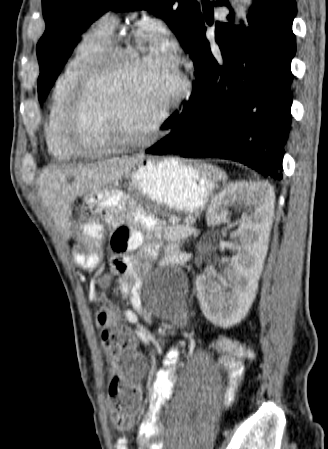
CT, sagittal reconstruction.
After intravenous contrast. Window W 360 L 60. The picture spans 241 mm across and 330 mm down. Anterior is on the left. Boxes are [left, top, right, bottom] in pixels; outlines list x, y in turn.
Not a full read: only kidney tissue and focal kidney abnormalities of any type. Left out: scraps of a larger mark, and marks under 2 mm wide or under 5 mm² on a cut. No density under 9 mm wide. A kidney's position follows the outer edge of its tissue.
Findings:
Left kidney tissue: outline [242, 180, 266, 180, 272, 186, 275, 194, 275, 211, 272, 222, 268, 250, 265, 257, 256, 297, 252, 304, 252, 307, 242, 321, 235, 327, 232, 329, 220, 329, 213, 325, 201, 312, 196, 291, 196, 279, 205, 271, 216, 271, 219, 273, 220, 272, 216, 270, 215, 266, 220, 262, 223, 257, 228, 257, 235, 246, 238, 224, 242, 217, 245, 208, 239, 205, 232, 207, 230, 223, 226, 223, 224, 225, 212, 225, 208, 222, 208, 206, 214, 196, 217, 196, 227, 186, 227, 184, 235, 184].
The left kidney shows no marked abnormality here.